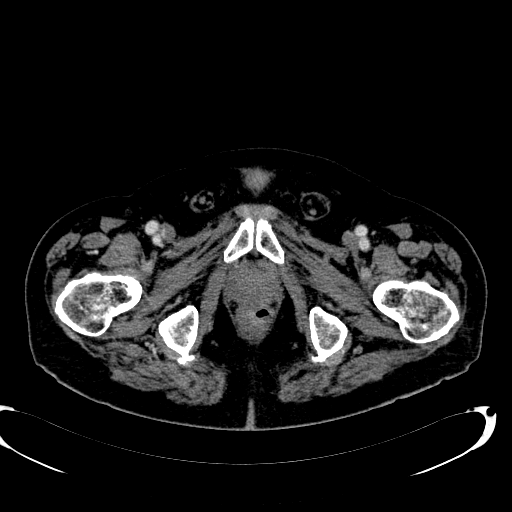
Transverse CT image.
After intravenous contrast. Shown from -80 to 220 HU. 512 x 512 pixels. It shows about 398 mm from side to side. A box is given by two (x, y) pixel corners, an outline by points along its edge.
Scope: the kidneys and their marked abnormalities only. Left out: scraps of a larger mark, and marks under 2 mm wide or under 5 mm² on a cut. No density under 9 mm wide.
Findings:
No kidney is on this slice, which lies roughly 22 cm below the level of the kidneys.